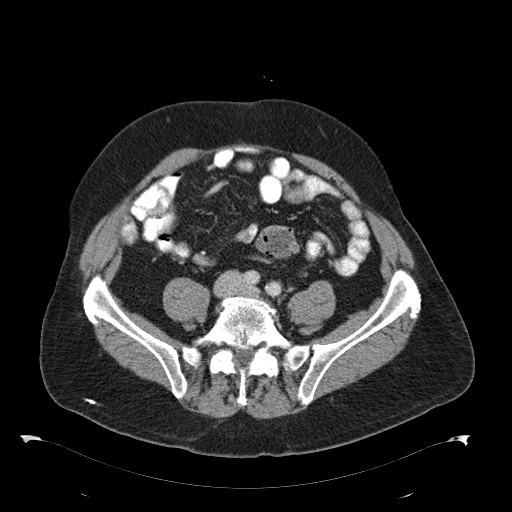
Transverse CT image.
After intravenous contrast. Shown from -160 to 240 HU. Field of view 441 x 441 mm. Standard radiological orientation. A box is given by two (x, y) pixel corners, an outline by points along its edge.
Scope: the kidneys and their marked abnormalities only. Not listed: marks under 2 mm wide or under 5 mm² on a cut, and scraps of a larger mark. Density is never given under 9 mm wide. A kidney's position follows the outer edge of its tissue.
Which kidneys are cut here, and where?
The slice lies below the level of the kidneys, by roughly 7 cm; no kidney tissue is cut.
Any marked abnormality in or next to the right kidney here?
No.
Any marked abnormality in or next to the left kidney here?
No.